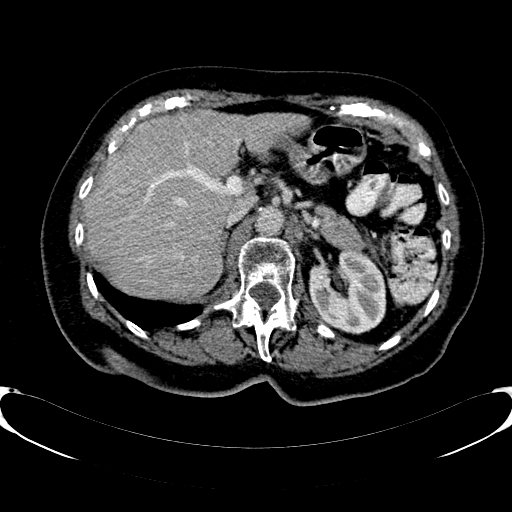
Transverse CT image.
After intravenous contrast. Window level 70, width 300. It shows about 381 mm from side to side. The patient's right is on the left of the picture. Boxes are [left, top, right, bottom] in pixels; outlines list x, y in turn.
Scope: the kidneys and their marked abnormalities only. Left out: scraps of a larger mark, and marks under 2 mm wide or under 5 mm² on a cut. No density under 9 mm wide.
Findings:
The right kidney is not seen on this cut. Left kidney [307, 250, 388, 335]; the slice crosses its middle third.
The left kidney shows no marked focal abnormality here.